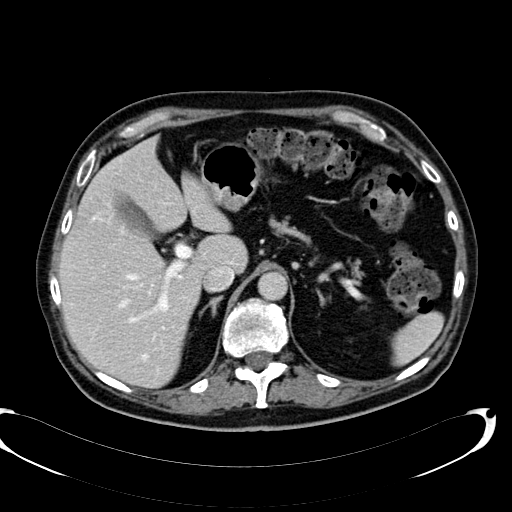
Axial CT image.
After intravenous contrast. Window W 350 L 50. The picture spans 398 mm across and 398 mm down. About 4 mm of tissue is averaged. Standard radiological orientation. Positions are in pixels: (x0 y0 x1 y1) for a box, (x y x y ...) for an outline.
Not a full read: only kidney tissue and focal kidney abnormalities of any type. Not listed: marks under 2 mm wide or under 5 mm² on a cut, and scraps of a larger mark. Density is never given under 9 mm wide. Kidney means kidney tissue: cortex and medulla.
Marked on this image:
This slice is less than 3 cm above the level of the kidneys and shows no kidney.